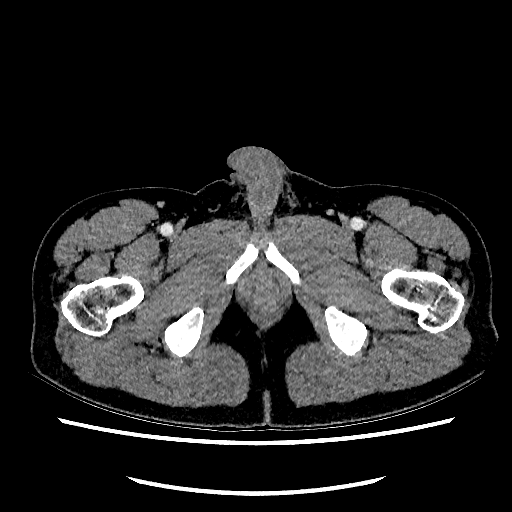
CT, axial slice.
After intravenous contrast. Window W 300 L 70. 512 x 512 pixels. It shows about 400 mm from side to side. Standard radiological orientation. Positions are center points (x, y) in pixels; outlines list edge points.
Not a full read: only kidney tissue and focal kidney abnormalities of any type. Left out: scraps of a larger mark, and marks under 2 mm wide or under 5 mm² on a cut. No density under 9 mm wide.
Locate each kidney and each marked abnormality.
This slice is roughly 22 cm below the level of the kidneys and shows no kidney.